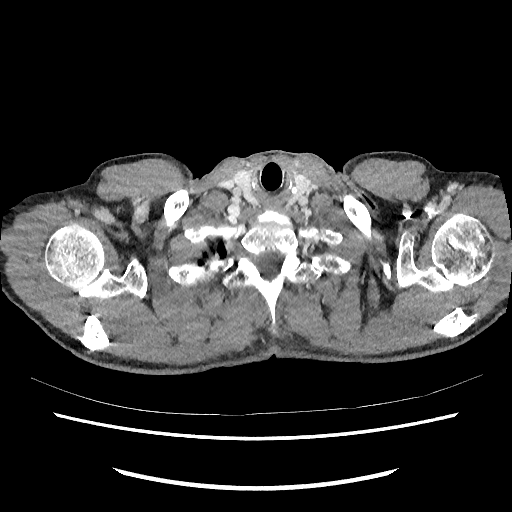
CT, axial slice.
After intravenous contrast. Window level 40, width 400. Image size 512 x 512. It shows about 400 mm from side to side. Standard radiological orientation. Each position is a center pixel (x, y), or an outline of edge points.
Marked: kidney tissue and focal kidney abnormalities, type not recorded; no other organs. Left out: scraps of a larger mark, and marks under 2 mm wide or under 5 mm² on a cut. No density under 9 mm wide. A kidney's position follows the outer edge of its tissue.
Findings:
The slice lies above the level of the kidneys, by about 27 cm; no kidney tissue is cut.